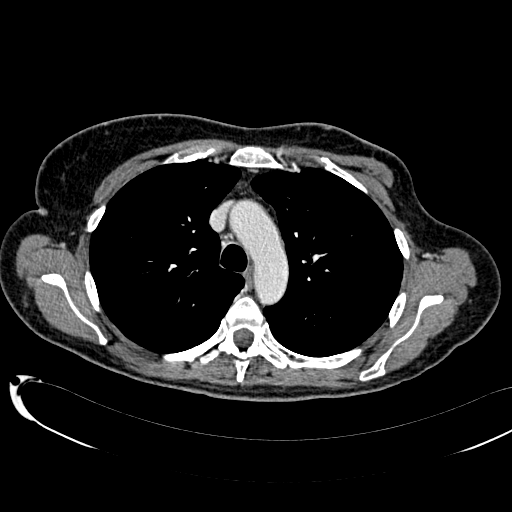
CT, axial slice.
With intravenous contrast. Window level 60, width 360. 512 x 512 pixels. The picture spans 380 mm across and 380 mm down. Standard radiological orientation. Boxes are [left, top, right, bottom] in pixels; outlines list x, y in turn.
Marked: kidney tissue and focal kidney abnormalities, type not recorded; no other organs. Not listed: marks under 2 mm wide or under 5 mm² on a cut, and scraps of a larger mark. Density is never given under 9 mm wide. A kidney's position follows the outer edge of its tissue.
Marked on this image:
This slice is roughly 18 cm above the level of the kidneys and shows no kidney.